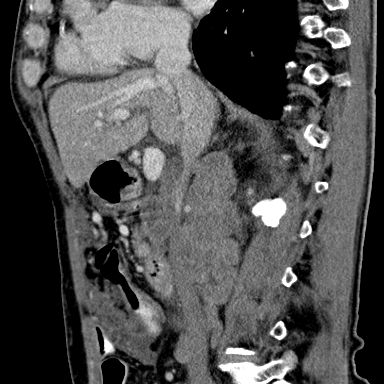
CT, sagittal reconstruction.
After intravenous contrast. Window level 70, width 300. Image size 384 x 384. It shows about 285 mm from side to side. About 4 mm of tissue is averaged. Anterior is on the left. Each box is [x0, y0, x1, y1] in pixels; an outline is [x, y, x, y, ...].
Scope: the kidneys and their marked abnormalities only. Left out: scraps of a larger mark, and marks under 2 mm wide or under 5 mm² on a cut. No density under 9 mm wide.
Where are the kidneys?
No right kidney tissue is outlined on this cut, only the focal lesion.
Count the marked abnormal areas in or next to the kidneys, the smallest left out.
One.
- Focal lesion of the right kidney, at [239, 215, 253, 220]; seen only at its margin on this cut.